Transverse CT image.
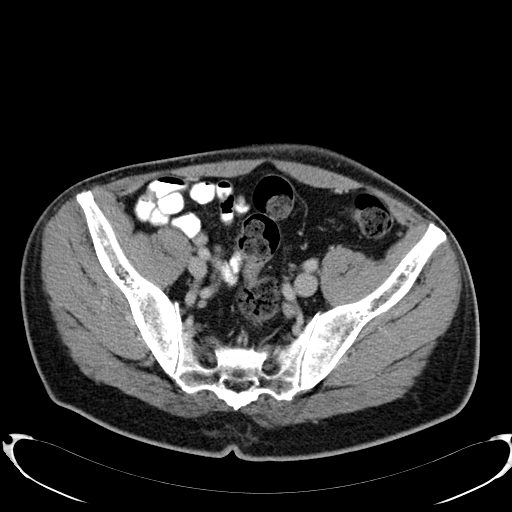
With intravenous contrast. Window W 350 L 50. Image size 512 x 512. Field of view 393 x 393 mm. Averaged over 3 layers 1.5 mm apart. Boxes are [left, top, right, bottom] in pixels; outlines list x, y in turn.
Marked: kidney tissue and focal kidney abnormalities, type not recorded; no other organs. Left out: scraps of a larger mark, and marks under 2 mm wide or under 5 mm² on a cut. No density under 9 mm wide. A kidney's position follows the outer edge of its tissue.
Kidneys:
No kidney is on this slice, which lies roughly 10 cm below the level of the kidneys.